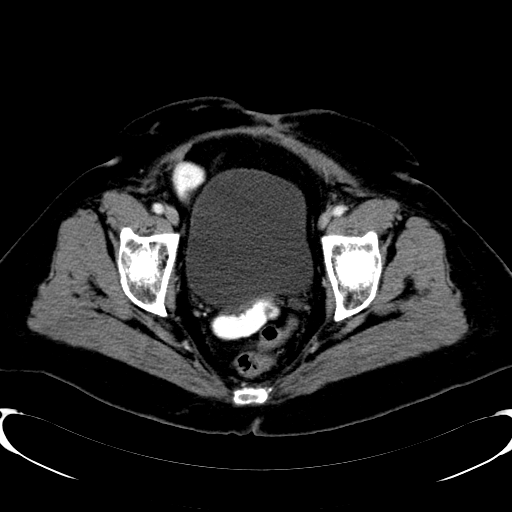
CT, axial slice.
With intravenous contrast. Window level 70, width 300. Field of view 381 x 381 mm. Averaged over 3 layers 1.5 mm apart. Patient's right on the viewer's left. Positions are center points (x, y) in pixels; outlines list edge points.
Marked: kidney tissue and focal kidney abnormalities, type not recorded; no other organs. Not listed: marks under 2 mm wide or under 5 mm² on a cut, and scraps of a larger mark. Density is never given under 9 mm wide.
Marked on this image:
No kidney is on this slice, which lies about 14 cm below the level of the kidneys.